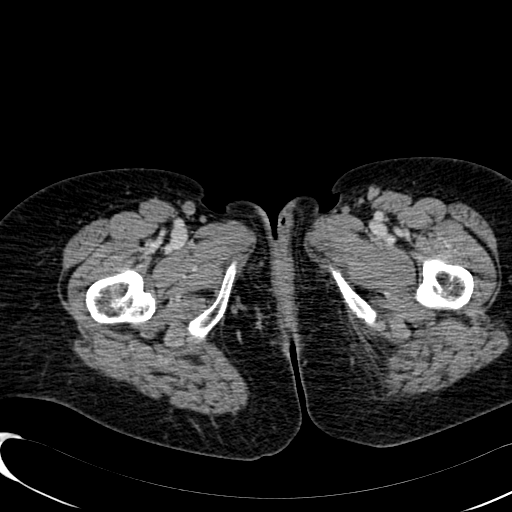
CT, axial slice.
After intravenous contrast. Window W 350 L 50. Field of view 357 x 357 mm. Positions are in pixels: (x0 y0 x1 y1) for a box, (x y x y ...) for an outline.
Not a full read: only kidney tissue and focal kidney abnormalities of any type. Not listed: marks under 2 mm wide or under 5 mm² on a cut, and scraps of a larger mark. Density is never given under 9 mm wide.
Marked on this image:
The slice lies below the level of the kidneys, by roughly 22 cm; no kidney tissue is cut.